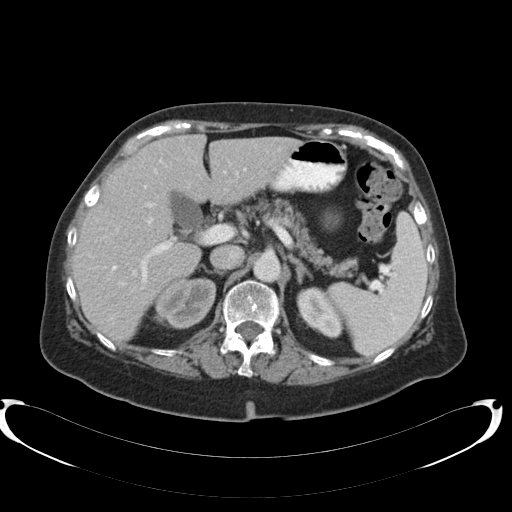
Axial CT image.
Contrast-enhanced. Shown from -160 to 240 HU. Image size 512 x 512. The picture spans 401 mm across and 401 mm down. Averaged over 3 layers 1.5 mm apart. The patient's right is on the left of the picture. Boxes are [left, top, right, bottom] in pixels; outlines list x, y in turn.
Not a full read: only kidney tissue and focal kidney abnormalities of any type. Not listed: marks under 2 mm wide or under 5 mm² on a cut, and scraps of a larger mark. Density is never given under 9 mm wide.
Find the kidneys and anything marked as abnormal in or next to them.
Right kidney tissue: [152, 276, 218, 330], cut through its upper pole. Left kidney tissue: [295, 287, 344, 339], at the level of its upper pole.
No focal abnormality is marked in either kidney on this image.